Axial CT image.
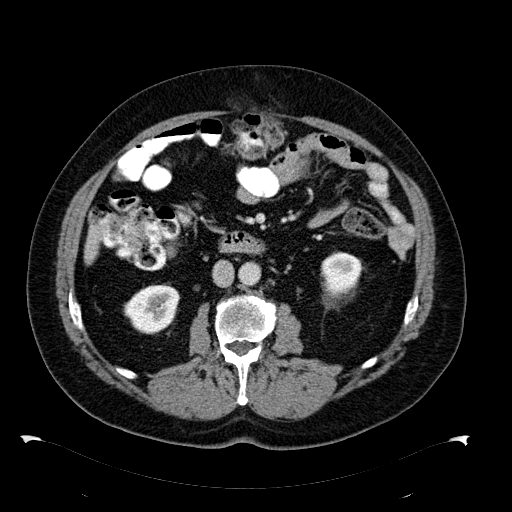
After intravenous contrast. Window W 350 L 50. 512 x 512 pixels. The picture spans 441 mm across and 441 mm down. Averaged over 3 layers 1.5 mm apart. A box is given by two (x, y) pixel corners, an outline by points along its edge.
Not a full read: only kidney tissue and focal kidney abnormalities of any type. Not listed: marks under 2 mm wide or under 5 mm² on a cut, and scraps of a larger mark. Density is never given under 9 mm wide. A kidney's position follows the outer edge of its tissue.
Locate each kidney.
Right kidney tissue: (123, 284)-(181, 335), cut through its lower pole. Left kidney tissue: (321, 250)-(363, 297), at the level of its lower pole.
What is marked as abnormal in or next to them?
No abnormality is recorded in either kidney on this cut.